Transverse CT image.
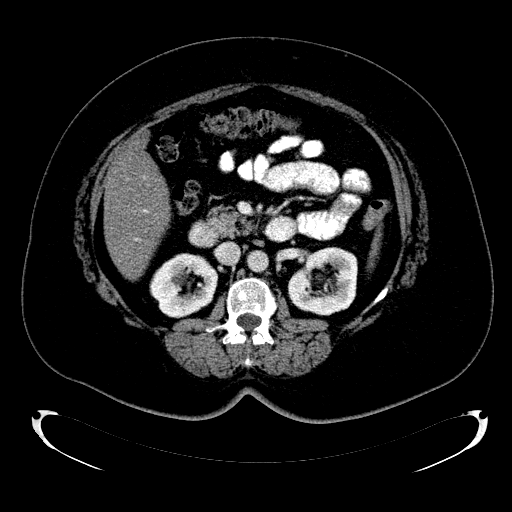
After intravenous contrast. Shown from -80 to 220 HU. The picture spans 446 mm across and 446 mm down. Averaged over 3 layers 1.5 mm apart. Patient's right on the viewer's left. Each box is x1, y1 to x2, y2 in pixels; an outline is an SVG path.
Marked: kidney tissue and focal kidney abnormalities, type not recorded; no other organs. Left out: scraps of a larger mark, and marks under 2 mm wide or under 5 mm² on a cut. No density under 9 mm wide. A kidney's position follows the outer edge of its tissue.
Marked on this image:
Right kidney tissue: outline M181 254L200 256L204 258L217 273V287L214 297L212 298L209 304L205 305L204 307L192 313L191 315L180 318H172L163 313L160 309V303L152 294V281L156 272L166 262Z. Left kidney tissue: outline M326 248H340L348 251L356 257V295L350 307L346 310L335 312L332 315H317L314 312L302 310L296 307L289 296L288 285L290 279L297 271L307 269V289L313 297H323L326 295L334 294L336 292V281L338 280L336 276L338 275V271L327 263L321 267H314L310 270L311 269L306 266V261L310 257V255Z, cut through its mid portion.
Area marked in the left renal sinus, at x1=313 y1=272 x2=328 y2=286; seen only at its margin on this cut; possibly part of the collecting system rather than a lesion.